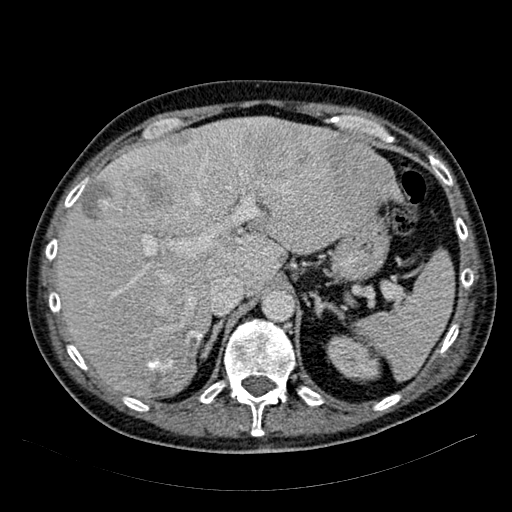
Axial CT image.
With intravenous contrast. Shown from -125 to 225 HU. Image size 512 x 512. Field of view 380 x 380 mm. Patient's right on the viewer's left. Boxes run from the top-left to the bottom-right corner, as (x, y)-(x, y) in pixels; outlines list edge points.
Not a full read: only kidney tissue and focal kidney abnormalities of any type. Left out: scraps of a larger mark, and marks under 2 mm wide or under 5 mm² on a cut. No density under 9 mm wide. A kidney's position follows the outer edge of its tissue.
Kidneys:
The right kidney is not seen on this cut. Left kidney tissue: outline (340, 337) (347, 337) (357, 340) (368, 348) (370, 355) (378, 359) (379, 362) (380, 373) (377, 377) (374, 379) (366, 380) (349, 379) (345, 377) (342, 372) (331, 363) (328, 352) (328, 344) (332, 340); the slice crosses its upper pole.
Left renal focal abnormality, at (368, 349)-(375, 358); seen only at its margin on this cut.